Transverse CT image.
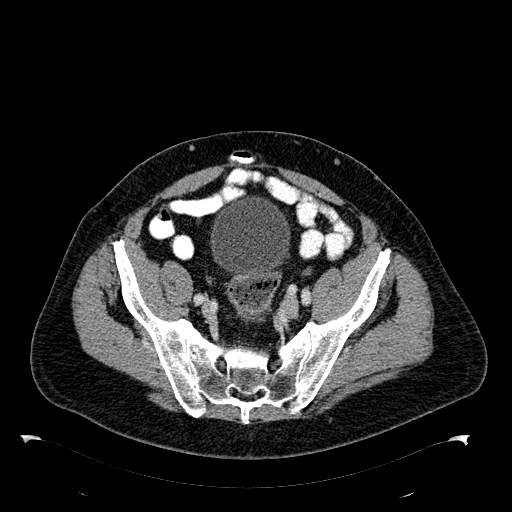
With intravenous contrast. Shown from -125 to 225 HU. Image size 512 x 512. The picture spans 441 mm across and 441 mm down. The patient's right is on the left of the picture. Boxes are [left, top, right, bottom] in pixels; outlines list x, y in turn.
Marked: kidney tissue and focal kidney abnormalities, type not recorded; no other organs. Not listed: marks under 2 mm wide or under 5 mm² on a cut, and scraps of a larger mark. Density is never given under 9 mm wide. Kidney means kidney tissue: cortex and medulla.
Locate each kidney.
The slice lies below the level of the kidneys, by roughly 11 cm; no kidney tissue is cut.
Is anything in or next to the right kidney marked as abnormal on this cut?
No.
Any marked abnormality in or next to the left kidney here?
No.